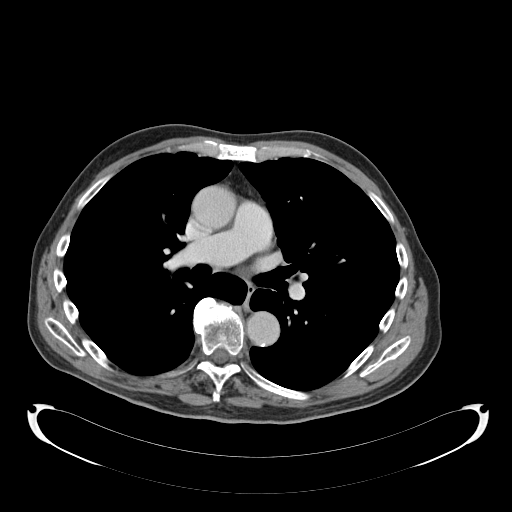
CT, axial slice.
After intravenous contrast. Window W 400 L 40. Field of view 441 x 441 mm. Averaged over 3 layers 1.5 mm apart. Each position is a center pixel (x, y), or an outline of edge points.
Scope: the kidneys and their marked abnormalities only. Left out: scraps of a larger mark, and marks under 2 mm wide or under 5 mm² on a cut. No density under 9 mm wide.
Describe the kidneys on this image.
This slice is about 13 cm above the level of the kidneys and shows no kidney.